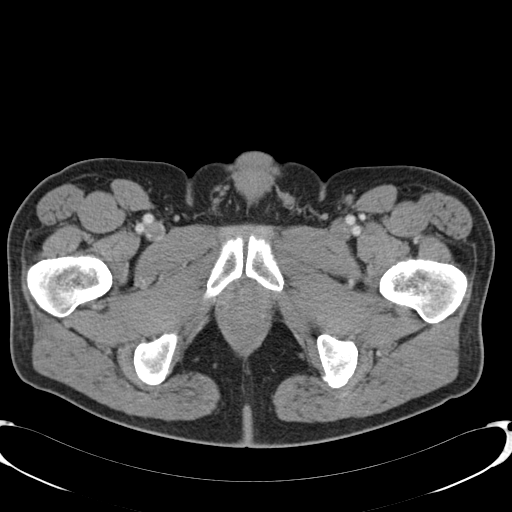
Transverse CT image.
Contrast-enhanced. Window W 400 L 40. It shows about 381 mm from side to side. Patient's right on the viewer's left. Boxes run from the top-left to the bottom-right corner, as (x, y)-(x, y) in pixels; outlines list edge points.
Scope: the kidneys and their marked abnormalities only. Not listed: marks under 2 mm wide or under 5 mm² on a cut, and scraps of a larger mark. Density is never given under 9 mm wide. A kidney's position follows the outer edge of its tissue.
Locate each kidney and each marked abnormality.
This slice is about 24 cm below the level of the kidneys and shows no kidney.